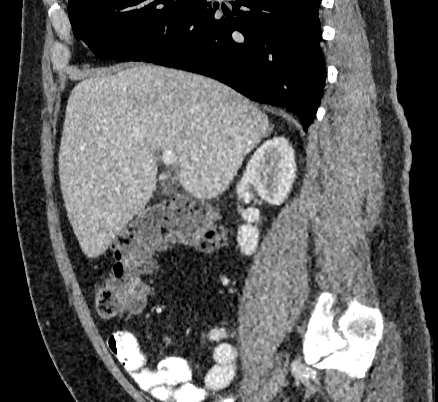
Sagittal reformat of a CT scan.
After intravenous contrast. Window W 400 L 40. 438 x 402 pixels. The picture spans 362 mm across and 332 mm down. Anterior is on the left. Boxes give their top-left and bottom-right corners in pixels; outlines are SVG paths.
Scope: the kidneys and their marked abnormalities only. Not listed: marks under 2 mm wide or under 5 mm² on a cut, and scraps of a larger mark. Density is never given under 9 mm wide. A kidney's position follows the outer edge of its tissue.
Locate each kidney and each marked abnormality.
Right kidney tissue: in two parts, outline M275 136H282L286 138L292 147L295 155L296 178L289 191L288 196L279 203L268 204L259 194L253 190L247 199H240L238 194V186L247 169L251 158L264 143Z and outline M243 225H252L259 228V242L255 247V251L253 253H242L241 248L238 244V228Z.
No focal abnormality is marked in the right kidney on this image.